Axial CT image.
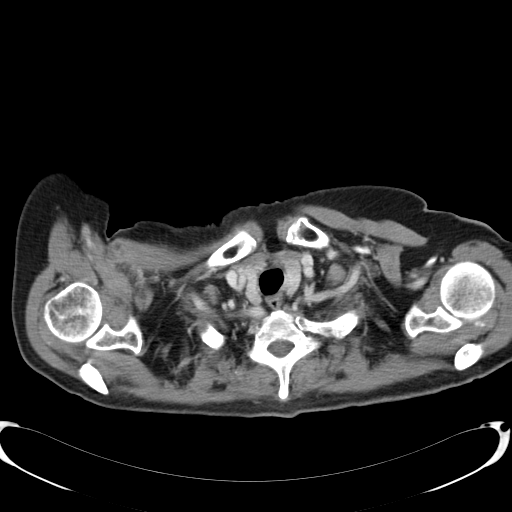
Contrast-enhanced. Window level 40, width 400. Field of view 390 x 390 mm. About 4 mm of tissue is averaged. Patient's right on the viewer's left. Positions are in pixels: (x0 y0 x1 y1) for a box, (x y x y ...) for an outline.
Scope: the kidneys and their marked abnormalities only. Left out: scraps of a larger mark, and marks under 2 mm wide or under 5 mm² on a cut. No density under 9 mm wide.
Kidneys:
This slice is roughly 26 cm above the level of the kidney and shows no kidney.